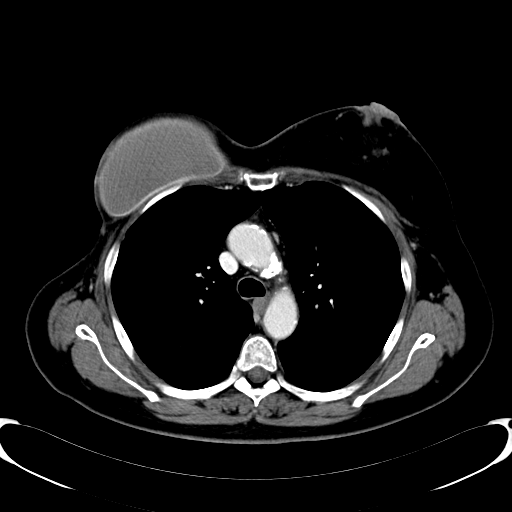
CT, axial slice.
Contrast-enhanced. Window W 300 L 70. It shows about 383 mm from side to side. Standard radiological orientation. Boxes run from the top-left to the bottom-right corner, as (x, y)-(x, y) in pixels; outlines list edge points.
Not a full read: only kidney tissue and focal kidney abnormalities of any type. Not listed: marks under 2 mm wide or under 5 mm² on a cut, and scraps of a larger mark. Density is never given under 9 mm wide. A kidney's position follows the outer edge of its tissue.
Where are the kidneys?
The slice lies above the level of the kidneys, by about 18 cm; no kidney tissue is cut.
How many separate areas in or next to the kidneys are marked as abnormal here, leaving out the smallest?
None.